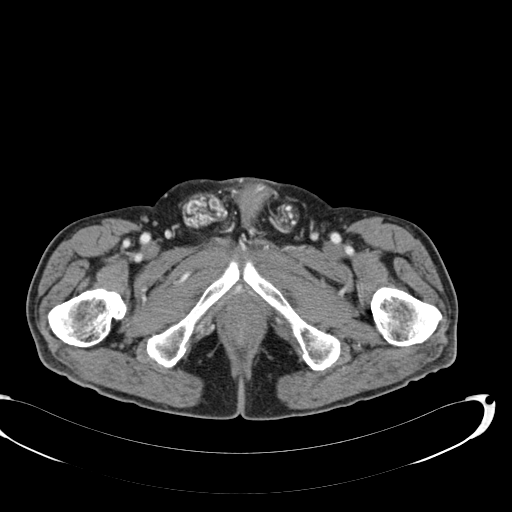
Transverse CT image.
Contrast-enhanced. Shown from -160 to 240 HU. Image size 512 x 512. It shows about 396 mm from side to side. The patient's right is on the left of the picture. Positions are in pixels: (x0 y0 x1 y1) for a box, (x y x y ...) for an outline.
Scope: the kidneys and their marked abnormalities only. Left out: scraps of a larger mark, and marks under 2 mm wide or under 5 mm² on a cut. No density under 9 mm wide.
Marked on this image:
The slice lies below the level of the kidney, by about 21 cm; no kidney tissue is cut.